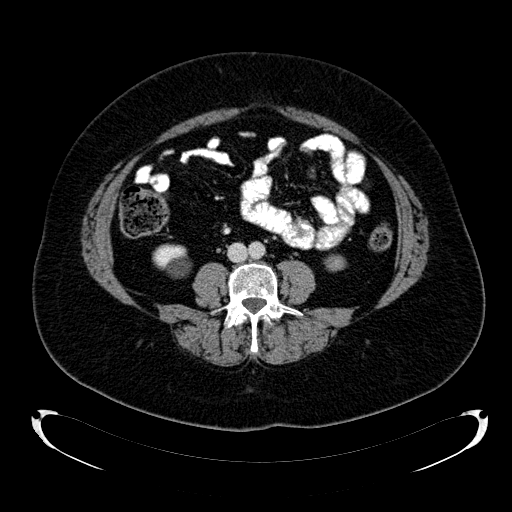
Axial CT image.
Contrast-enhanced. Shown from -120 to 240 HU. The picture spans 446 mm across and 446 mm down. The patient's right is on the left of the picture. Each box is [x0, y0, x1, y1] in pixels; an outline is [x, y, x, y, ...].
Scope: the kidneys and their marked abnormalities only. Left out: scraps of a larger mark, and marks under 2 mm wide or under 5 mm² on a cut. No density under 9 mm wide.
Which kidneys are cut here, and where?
Right kidney tissue: outline [166, 245, 183, 247, 185, 248, 186, 255, 180, 257, 175, 257, 170, 260, 164, 268, 155, 263, 153, 256, 158, 248], cut through its lower third. Left kidney [323, 253, 348, 273]; the slice crosses its lower third.
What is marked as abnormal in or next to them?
- The right kidney has an abnormality of 2.4 x 2.1 cm, posteromedial part, at [164, 255, 193, 280]; attenuation near 5 HU, hypodense to the adjacent parenchyma (160 HU).
No focal abnormality is marked in the left kidney on this image.